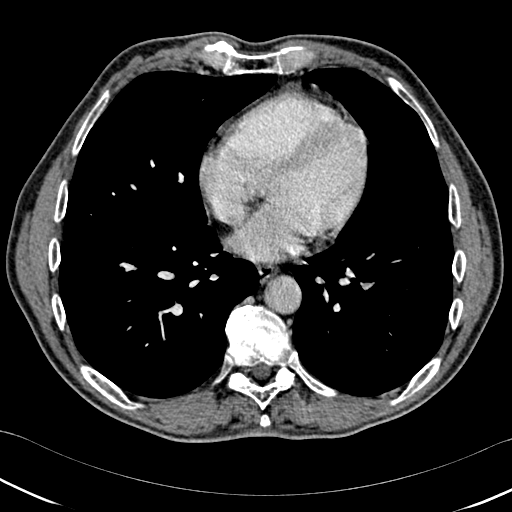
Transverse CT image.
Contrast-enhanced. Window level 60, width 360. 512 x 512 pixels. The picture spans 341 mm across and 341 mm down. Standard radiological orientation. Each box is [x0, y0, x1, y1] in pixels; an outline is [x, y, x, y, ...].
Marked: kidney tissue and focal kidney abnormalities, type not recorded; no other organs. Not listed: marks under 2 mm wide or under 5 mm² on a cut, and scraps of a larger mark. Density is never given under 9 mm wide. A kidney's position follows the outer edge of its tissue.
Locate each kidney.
The slice lies above the level of the kidneys, by roughly 8 cm; no kidney tissue is cut.
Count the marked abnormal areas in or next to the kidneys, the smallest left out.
None.